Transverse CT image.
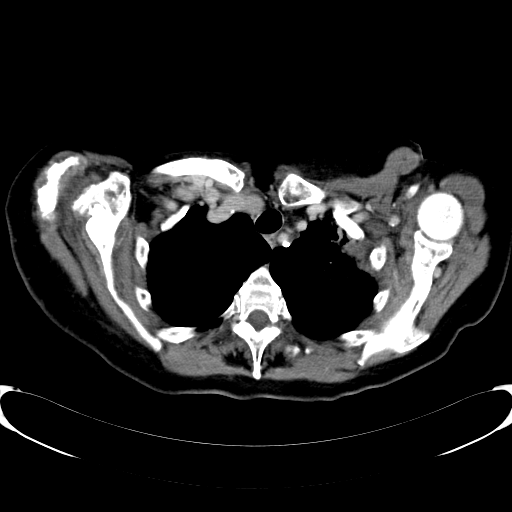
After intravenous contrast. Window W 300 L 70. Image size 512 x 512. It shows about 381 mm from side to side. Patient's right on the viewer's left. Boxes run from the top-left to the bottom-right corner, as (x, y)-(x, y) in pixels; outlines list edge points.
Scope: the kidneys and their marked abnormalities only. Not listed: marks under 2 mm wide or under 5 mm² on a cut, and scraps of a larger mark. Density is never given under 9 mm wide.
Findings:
The slice lies above the level of the kidneys, by about 17 cm; no kidney tissue is cut.